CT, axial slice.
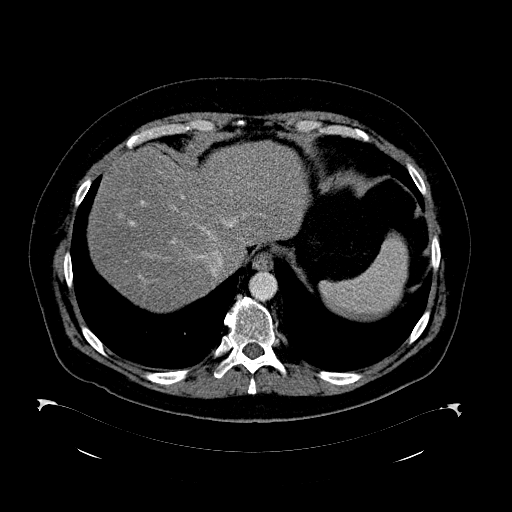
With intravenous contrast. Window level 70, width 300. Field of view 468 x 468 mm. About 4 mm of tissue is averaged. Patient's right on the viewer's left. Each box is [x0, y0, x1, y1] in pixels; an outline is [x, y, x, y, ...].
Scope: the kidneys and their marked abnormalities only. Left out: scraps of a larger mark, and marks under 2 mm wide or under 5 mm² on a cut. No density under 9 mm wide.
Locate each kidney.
The slice lies above the level of the kidneys, by about 5 cm; no kidney tissue is cut.
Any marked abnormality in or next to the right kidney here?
No.
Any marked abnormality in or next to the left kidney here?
No.